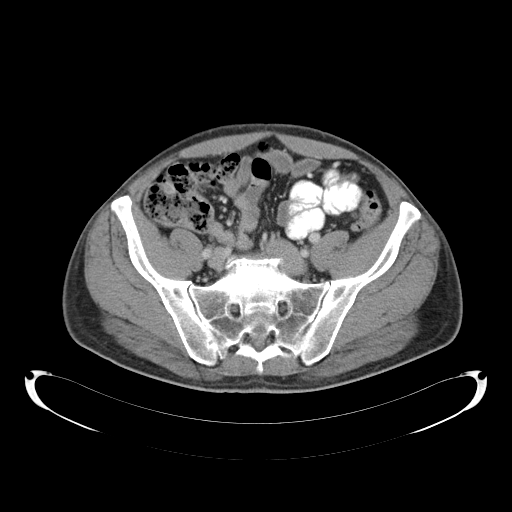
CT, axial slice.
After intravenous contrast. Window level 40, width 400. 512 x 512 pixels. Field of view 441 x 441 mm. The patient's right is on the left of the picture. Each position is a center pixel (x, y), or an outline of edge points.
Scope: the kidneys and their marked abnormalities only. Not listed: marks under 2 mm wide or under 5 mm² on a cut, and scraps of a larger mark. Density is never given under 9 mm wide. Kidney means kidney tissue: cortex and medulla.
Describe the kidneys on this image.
This slice is roughly 7 cm below the level of the kidneys and shows no kidney.